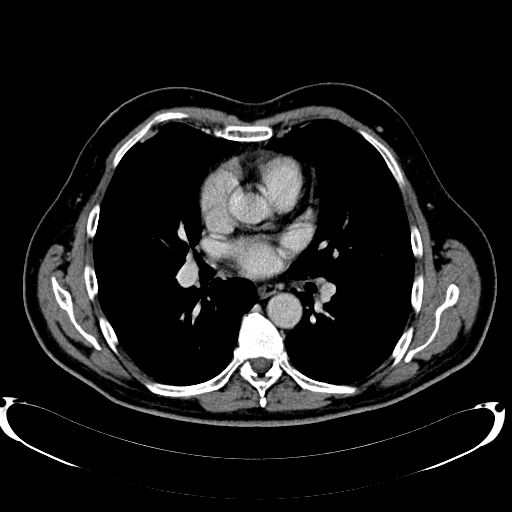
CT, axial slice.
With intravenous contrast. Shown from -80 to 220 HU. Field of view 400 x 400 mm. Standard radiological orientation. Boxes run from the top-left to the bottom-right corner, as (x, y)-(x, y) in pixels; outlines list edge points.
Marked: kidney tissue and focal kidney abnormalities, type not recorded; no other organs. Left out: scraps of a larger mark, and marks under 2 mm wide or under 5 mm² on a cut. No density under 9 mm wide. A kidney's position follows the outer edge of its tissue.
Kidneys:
No kidney is on this slice, which lies about 11 cm above the level of the kidneys.